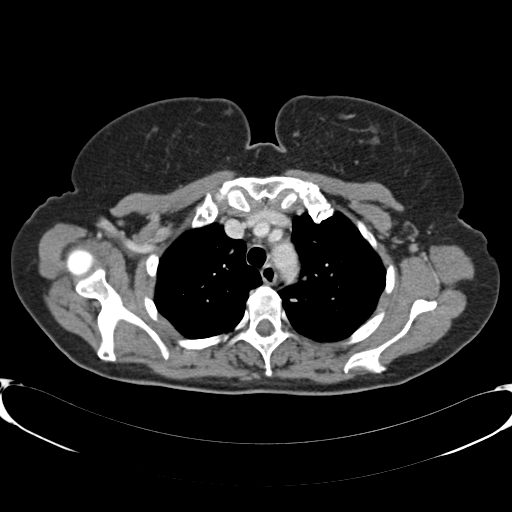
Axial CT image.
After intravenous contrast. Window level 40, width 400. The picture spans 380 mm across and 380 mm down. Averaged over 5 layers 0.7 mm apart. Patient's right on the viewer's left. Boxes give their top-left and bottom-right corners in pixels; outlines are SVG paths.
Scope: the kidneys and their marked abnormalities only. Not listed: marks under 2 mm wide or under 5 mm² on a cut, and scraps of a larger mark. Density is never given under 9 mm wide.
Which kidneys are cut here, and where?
The slice lies above the level of the kidneys, by about 16 cm; no kidney tissue is cut.
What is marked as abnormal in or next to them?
None.